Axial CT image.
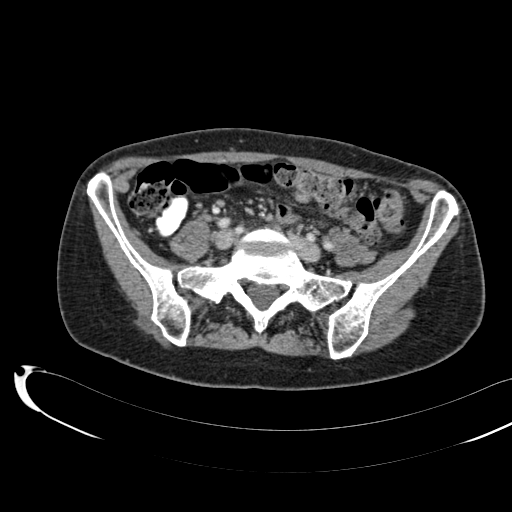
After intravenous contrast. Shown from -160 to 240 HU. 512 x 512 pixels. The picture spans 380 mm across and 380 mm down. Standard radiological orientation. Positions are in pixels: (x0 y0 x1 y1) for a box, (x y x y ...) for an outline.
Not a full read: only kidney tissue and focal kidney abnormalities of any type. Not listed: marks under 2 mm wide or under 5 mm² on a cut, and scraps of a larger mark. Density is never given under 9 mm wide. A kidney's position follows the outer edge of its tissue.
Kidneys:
This slice is about 8 cm below the level of the kidneys and shows no kidney.